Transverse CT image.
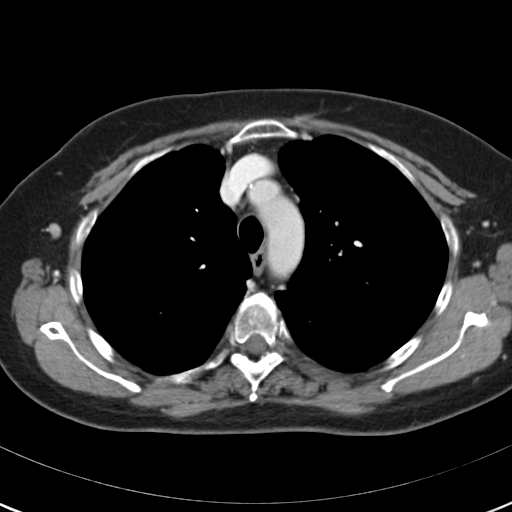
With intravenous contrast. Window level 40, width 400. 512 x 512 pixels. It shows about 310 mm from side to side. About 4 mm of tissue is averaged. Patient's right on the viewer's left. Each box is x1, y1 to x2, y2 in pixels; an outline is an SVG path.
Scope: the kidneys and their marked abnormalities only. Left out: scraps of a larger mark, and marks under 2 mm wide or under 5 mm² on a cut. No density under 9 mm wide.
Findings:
This slice is roughly 18 cm above the level of the kidneys and shows no kidney.